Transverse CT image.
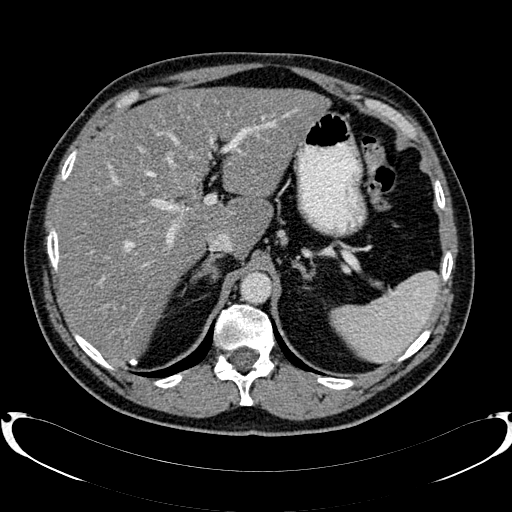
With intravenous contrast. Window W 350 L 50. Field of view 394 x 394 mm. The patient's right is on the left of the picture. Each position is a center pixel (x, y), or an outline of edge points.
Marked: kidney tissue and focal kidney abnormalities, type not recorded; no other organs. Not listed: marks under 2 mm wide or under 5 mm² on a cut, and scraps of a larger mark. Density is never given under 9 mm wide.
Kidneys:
No kidney is on this slice, which lies less than 3 cm above the level of the kidneys.